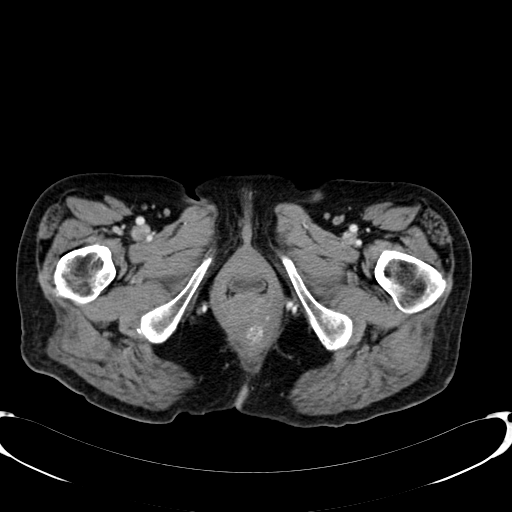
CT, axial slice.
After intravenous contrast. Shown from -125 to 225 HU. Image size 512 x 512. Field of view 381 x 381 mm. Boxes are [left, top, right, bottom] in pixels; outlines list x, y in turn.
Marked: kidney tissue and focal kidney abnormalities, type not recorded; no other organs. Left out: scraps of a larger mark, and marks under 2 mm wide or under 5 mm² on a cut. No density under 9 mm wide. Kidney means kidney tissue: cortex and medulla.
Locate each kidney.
The slice lies below the level of the kidney, by about 18 cm; no kidney tissue is cut.
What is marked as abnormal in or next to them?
None.